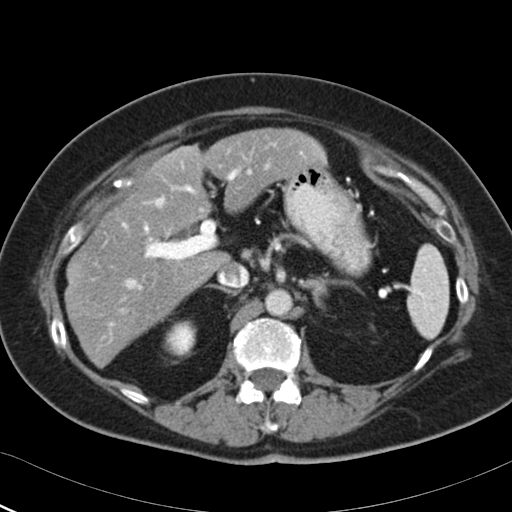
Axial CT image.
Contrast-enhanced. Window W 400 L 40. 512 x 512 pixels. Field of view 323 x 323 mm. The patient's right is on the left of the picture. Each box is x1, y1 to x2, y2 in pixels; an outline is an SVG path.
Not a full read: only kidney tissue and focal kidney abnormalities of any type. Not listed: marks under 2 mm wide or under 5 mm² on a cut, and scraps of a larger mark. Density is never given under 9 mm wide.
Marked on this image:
Right kidney tissue: outline M184 325L188 326L194 333L193 345L191 348L183 353H179L173 350L170 346V336L172 332L178 326Z, at the level of its upper pole. The left kidney is not seen on this cut.
The right kidney shows no marked focal abnormality here.